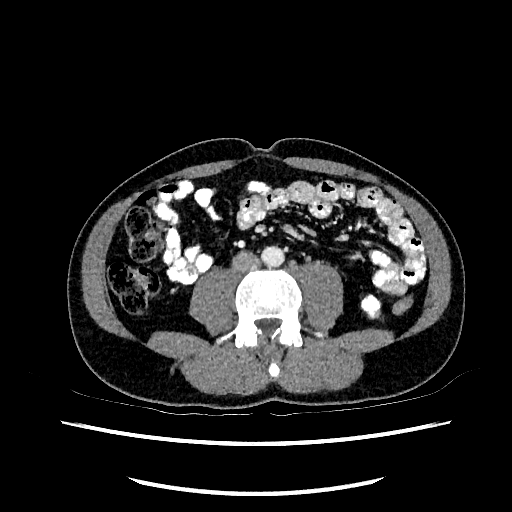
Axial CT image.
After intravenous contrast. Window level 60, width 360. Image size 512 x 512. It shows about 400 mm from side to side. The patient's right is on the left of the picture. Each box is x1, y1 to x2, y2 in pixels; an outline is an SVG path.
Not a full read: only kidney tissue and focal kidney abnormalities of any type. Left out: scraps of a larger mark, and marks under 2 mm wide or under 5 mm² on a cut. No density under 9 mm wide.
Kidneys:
This slice is less than 3 cm below the level of the kidneys and shows no kidney.